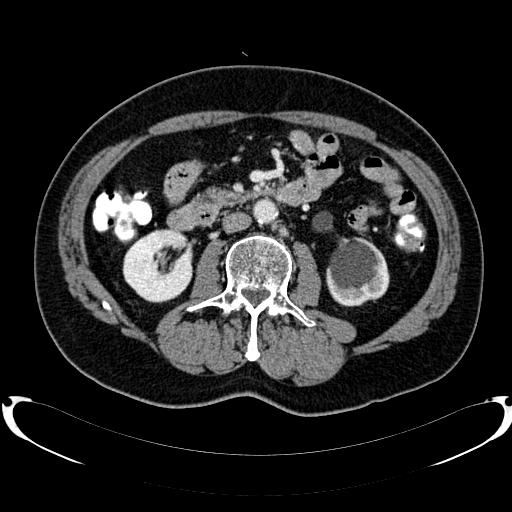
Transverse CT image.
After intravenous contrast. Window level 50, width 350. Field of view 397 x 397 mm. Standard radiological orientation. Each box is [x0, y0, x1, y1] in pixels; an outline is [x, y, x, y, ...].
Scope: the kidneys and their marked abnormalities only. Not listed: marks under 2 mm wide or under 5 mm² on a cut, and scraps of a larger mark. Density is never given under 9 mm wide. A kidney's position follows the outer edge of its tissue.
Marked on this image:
The right renal parenchyma is at [122, 229, 194, 303]. Left kidney [324, 238, 391, 307].
No lesion is recorded in either kidney on this cut.